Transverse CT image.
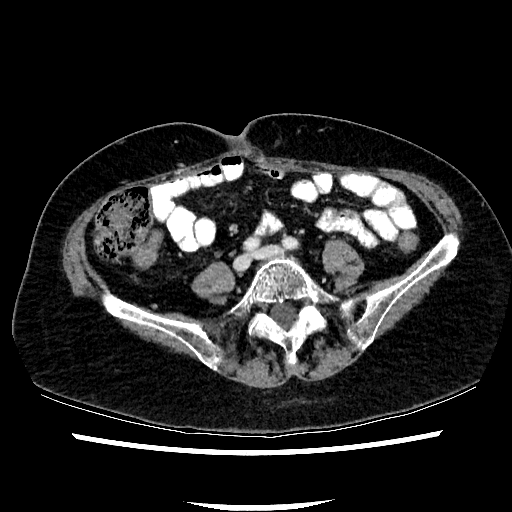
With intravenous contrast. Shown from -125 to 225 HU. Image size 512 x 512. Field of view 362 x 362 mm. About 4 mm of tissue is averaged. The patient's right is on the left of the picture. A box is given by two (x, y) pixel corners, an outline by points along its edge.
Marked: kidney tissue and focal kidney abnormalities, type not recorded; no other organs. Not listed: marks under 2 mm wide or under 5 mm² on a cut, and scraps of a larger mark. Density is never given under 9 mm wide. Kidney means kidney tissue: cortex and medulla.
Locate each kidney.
The slice lies below the level of the kidneys, by roughly 3 cm; no kidney tissue is cut.
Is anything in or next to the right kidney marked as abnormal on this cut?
No.
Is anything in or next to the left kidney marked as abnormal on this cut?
No.